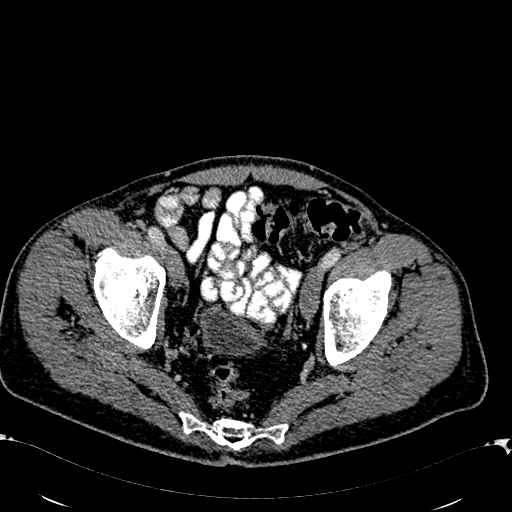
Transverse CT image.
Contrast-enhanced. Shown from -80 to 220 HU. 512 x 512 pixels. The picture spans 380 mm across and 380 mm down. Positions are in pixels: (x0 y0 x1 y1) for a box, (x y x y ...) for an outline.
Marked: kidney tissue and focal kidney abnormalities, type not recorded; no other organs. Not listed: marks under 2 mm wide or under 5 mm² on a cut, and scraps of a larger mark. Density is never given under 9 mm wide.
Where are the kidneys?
The slice lies below the level of the kidneys, by roughly 7 cm; no kidney tissue is cut.
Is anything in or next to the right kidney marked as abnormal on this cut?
No.
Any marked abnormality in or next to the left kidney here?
No.